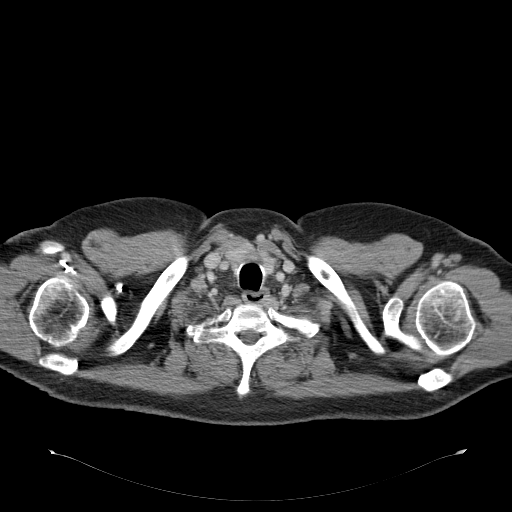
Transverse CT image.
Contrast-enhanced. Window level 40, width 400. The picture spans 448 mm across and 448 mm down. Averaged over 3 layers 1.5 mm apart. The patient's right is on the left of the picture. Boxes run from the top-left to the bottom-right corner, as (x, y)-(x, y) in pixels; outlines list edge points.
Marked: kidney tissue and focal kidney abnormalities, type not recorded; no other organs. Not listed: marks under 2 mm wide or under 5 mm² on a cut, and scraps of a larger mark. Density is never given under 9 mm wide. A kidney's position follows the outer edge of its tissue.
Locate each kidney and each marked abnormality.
This slice is about 29 cm above the level of the kidneys and shows no kidney.